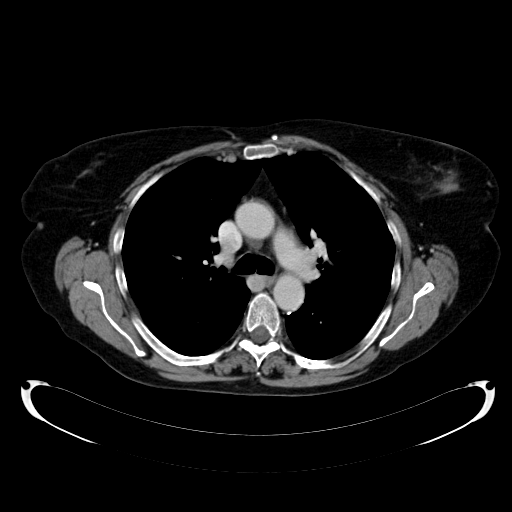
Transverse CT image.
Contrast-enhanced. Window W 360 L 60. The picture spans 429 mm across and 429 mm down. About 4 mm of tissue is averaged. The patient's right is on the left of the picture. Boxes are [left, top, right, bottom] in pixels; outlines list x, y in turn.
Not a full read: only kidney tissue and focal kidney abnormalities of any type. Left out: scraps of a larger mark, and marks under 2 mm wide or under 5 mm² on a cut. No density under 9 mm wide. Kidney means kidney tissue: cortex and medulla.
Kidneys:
The slice lies above the level of the kidney, by about 16 cm; no kidney tissue is cut.